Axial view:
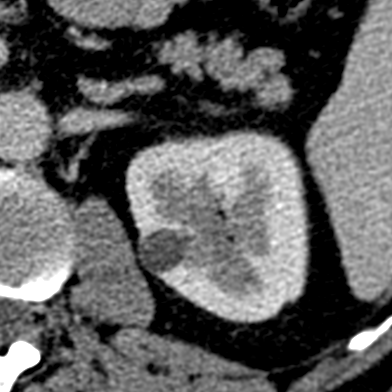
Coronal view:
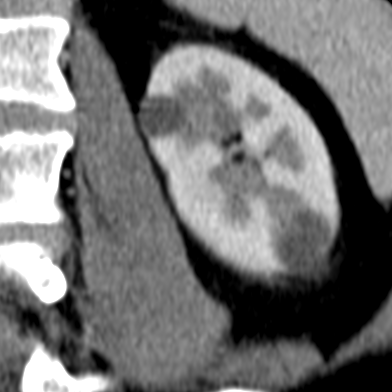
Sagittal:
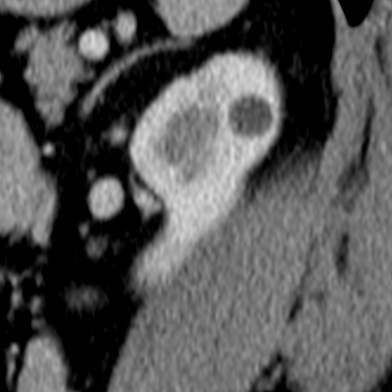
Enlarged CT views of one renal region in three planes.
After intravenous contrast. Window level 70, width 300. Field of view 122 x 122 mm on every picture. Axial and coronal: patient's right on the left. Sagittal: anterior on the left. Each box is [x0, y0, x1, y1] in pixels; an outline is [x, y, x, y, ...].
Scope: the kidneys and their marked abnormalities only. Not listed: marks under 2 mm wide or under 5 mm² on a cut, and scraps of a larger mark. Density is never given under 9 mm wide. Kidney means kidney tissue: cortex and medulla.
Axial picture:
Left kidney tissue: outline [230, 135, 257, 135, 262, 138, 272, 138, 279, 145, 288, 148, 293, 164, 298, 167, 300, 197, 305, 209, 305, 233, 307, 235, 307, 260, 303, 262, 303, 281, 298, 297, 292, 299, 288, 305, 280, 308, 274, 317, 270, 317, 262, 322, 237, 322, 224, 317, 218, 317, 210, 310, 194, 305, 183, 294, 177, 293, 160, 276, 161, 270, 166, 268, 171, 269, 180, 263, 187, 263, 194, 251, 194, 244, 185, 232, 162, 230, 160, 232, 148, 232, 140, 236, 137, 232, 137, 222, 132, 219, 130, 199, 125, 184, 130, 164, 140, 154, 151, 152, 154, 147, 174, 145, 178, 140, 215, 140], at the level of its upper pole.
Abnormality of the left kidney, medial part, 18 mm, outline [161, 230, 186, 232, 194, 243, 194, 252, 188, 263, 181, 263, 172, 269, 167, 268, 165, 270, 155, 270, 149, 272, 142, 267, 142, 263, 137, 255, 137, 242, 139, 238, 147, 232, 159, 232]; about 20 HU inside, darker than the nearby kidney tissue (about 85 HU).
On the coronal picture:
Left kidney tissue: outline [187, 44, 211, 45, 233, 59, 242, 60, 264, 75, 296, 103, 307, 114, 317, 129, 328, 154, 331, 176, 336, 189, 338, 225, 333, 227, 321, 215, 309, 213, 301, 209, 295, 212, 277, 231, 274, 243, 274, 248, 280, 263, 288, 269, 308, 271, 308, 277, 299, 278, 290, 275, 275, 276, 247, 271, 206, 245, 180, 217, 168, 187, 165, 172, 156, 159, 152, 139, 157, 136, 174, 136, 184, 131, 192, 118, 193, 109, 189, 101, 178, 94, 170, 98, 152, 98, 149, 95, 152, 75, 158, 64, 162, 60, 167, 59, 176, 46].
Abnormality of the left kidney, medial upper pole, 17 mm, outline [175, 94, 180, 94, 188, 99, 192, 105, 193, 116, 188, 127, 185, 131, 175, 136, 148, 136, 142, 130, 137, 115, 139, 105, 147, 98, 168, 98]. The left kidney has an abnormality of 21 mm, lateral part, outline [299, 209, 323, 215, 333, 225, 337, 234, 332, 243, 328, 259, 328, 269, 324, 271, 315, 272, 286, 269, 279, 263, 274, 251, 274, 238, 277, 229, 292, 213].
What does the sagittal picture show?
Left kidney [126, 55, 285, 280].
14 mm abnormality of the left kidney, posterior upper pole, outline [248, 97, 262, 98, 265, 100, 270, 110, 270, 122, 268, 127, 257, 136, 239, 136, 232, 128, 230, 110, 233, 104, 239, 98].
The abnormality at [135, 228, 196, 274] (axial), [135, 92, 195, 138] (coronal) and [228, 95, 272, 138] (sagittal) is one and the same: left kidney, medial upper pole, 18 mm wide, 13 mm deep and 13 mm tall on these cuts.